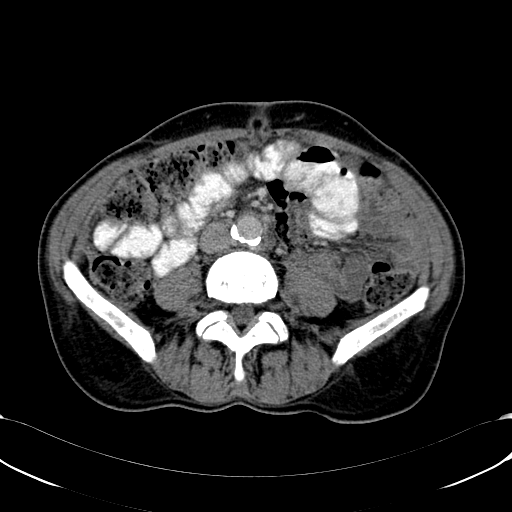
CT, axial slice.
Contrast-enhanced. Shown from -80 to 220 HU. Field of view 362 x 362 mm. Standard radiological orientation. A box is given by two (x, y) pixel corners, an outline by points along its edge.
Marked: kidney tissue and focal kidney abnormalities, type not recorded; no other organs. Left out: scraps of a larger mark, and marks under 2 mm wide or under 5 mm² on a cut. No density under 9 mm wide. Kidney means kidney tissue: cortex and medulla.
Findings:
The slice lies below the level of the kidneys, by less than 3 cm; no kidney tissue is cut.